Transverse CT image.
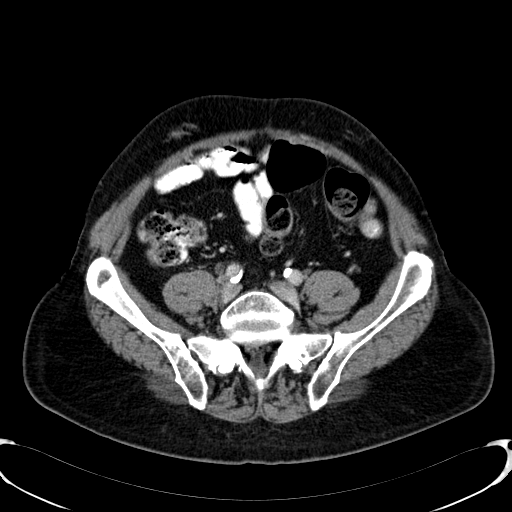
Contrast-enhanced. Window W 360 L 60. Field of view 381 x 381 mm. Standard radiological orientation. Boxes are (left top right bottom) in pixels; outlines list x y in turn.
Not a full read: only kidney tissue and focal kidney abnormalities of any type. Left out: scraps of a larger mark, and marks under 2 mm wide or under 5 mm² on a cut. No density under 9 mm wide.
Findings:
The slice lies below the level of the kidneys, by about 7 cm; no kidney tissue is cut.